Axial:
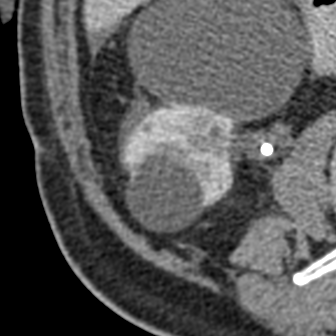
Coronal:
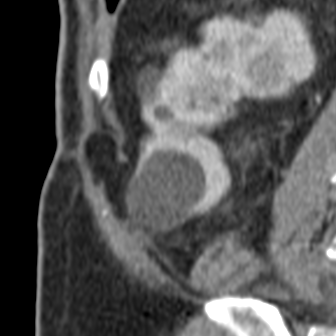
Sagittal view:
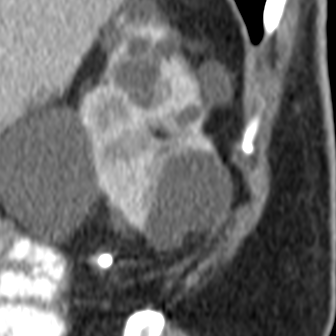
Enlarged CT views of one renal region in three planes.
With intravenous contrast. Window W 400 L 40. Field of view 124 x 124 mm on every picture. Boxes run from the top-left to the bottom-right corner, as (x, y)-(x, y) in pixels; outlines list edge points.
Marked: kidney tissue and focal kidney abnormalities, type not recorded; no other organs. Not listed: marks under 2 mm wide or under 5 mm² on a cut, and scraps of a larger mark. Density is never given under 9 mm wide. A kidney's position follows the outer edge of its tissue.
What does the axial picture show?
Right kidney tissue: outline (155, 98) (168, 100) (170, 102) (191, 102) (193, 104) (199, 104) (207, 109) (218, 111) (222, 114) (226, 114) (230, 118) (236, 118) (240, 122) (236, 125) (236, 139) (231, 151) (231, 183) (226, 193) (217, 202) (209, 205) (204, 210) (201, 210) (201, 188) (191, 173) (179, 163) (157, 153) (147, 158) (135, 174) (130, 176) (127, 172) (126, 164) (124, 162) (124, 147) (126, 145) (124, 133) (130, 130) (143, 114) (147, 114) (150, 111) (150, 103) (153, 102).
The right kidney has a focal lesion of 18 mm, outline (134, 100) (145, 100) (147, 102) (149, 102) (150, 103) (150, 112) (148, 114) (144, 114) (138, 120) (136, 125) (131, 130) (124, 134) (124, 141) (120, 141) (117, 137) (119, 133) (120, 128) (122, 126) (122, 119) (124, 117) (127, 109). Focal lesion of the right kidney, outline (159, 0) (280, 0) (286, 4) (299, 19) (306, 36) (306, 64) (301, 69) (301, 74) (294, 85) (292, 92) (277, 109) (259, 118) (253, 118) (248, 121) (229, 118) (225, 114) (221, 114) (211, 109) (206, 109) (198, 104) (192, 104) (190, 102) (169, 102) (167, 100) (160, 100) (156, 97) (152, 97) (146, 93) (134, 79) (129, 69) (129, 55) (126, 47) (129, 42) (131, 28) (136, 23) (140, 15); cut off by the picture's edge. Focal lesion of the right kidney, posterior part, 30 mm, at (124, 151)-(203, 232); attenuation near 10 HU, near water density, hypodense to the adjacent parenchyma (105 HU). Right renal focal lesion, at (208, 124)-(223, 139); smaller than 5 mm in this plane.
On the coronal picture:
Right kidney tissue: outline (274, 9) (284, 9) (303, 16) (305, 26) (309, 33) (310, 42) (314, 49) (314, 64) (310, 75) (306, 80) (294, 82) (288, 96) (250, 97) (245, 101) (233, 102) (224, 112) (220, 127) (218, 129) (203, 130) (201, 131) (217, 143) (222, 155) (226, 159) (229, 181) (217, 206) (212, 210) (195, 214) (195, 208) (208, 184) (208, 181) (201, 169) (200, 164) (178, 150) (156, 150) (141, 163) (142, 143) (151, 128) (143, 120) (145, 111) (161, 87) (169, 66) (173, 62) (176, 50) (181, 45) (197, 43) (202, 37) (201, 27) (208, 18) (221, 12) (228, 12) (238, 14) (246, 23) (249, 24) (260, 23) (264, 20) (266, 14).
Focal lesion of the right kidney, lateral part, 36 mm, at (124, 148)-(210, 233). Focal lesion of the right kidney, at (132, 63)-(164, 103); only its edge is cut here. Focal lesion of the right kidney, 9 mm, at (151, 103)-(176, 122). Right renal focal lesion, at (244, 13)-(267, 26).
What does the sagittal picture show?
Right kidney tissue: in two parts, outline (121, 44) (126, 44) (127, 50) (124, 56) (116, 59) (113, 66) (114, 82) (139, 109) (147, 109) (150, 107) (149, 102) (155, 91) (156, 81) (160, 73) (160, 66) (179, 49) (180, 50) (195, 82) (200, 104) (187, 106) (174, 120) (180, 128) (186, 129) (200, 114) (204, 114) (207, 120) (201, 128) (215, 147) (214, 153) (208, 150) (180, 150) (171, 156) (170, 160) (164, 165) (158, 177) (158, 189) (143, 231) (134, 230) (125, 226) (122, 222) (120, 214) (117, 211) (110, 211) (108, 209) (109, 201) (107, 199) (99, 198) (100, 189) (96, 173) (95, 153) (85, 120) (76, 115) (77, 110) (83, 103) (86, 93) (98, 82) (99, 78) (104, 73) (106, 66) (106, 50) (109, 48) (115, 48) and outline (119, 13) (125, 15) (131, 27) (138, 27) (146, 23) (154, 15) (164, 16) (169, 26) (165, 36) (162, 39) (157, 41) (154, 46) (148, 40) (143, 39) (141, 37) (138, 36) (130, 37) (123, 33) (114, 31) (112, 28) (112, 24) (115, 16).
Focal lesion of the right kidney, outline (29, 108) (60, 108) (72, 110) (79, 117) (85, 119) (95, 151) (97, 177) (101, 193) (81, 227) (71, 239) (56, 247) (48, 247) (33, 242) (23, 226) (0, 197) (0, 136) (18, 118) (25, 116) (25, 111); cut off by the picture's edge.
The right kidney has a focal lesion of 34 mm, outline (103, 28) (111, 28) (115, 31) (123, 32) (129, 36) (141, 36) (151, 41) (153, 47) (155, 46) (155, 42) (157, 40) (164, 36) (167, 29) (175, 28) (178, 30) (180, 40) (177, 51) (174, 56) (161, 66) (160, 76) (156, 83) (156, 91) (149, 104) (151, 108) (137, 109) (129, 98) (114, 84) (114, 61) (116, 57) (125, 54) (127, 46) (123, 44) (117, 48) (102, 48) (101, 42) (104, 35) (101, 29).
Focal lesion of the right kidney, 8 mm, at (109, 209)-(127, 233).
Right renal focal lesion, at (118, 0)-(160, 30); partly outside the picture.
45 mm focal lesion of the right kidney, posterior part, outline (178, 150) (210, 150) (213, 153) (220, 155) (221, 160) (231, 177) (230, 206) (226, 213) (227, 218) (216, 231) (190, 231) (184, 237) (180, 247) (175, 247) (169, 250) (157, 250) (147, 242) (146, 237) (143, 234) (125, 232) (140, 232) (143, 229) (157, 189) (157, 177) (163, 165) (169, 160) (170, 156).
29 mm focal lesion of the right kidney, posterior part, outline (210, 57) (217, 59) (225, 65) (233, 77) (231, 84) (235, 104) (213, 106) (203, 113) (188, 129) (182, 130) (173, 119) (186, 105) (196, 105) (199, 103) (194, 70).
The focal lesion at (124, 151)-(203, 232) (axial), (124, 148)-(210, 233) (coronal) and (123, 148)-(233, 252) (sagittal) is one and the same: right kidney, transverse 30 mm, AP 39 mm, craniocaudal 37 mm.